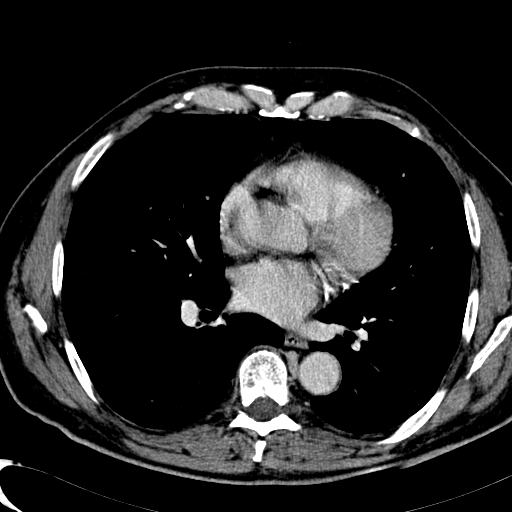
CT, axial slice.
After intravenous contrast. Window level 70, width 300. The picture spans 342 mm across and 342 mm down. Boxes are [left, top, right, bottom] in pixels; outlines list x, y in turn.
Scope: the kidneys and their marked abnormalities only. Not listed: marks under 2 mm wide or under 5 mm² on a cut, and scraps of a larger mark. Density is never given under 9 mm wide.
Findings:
This slice is about 12 cm above the level of the kidneys and shows no kidney.